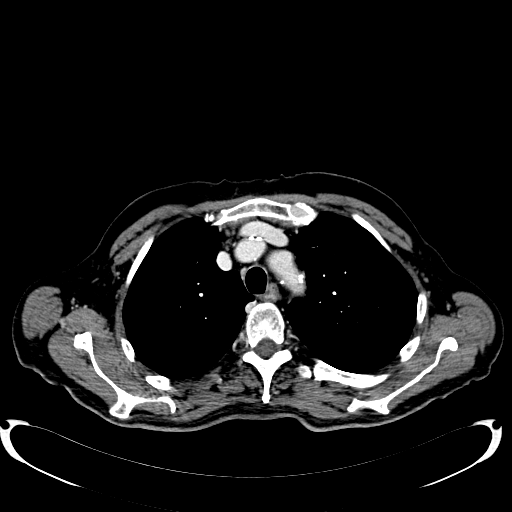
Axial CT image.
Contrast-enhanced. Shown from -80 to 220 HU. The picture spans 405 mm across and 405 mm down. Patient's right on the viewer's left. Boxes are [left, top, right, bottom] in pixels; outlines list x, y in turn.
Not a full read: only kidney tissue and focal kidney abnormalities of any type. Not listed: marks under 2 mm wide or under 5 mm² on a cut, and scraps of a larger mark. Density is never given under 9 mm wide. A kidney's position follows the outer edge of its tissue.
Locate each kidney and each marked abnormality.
This slice is roughly 23 cm above the level of the kidney and shows no kidney.